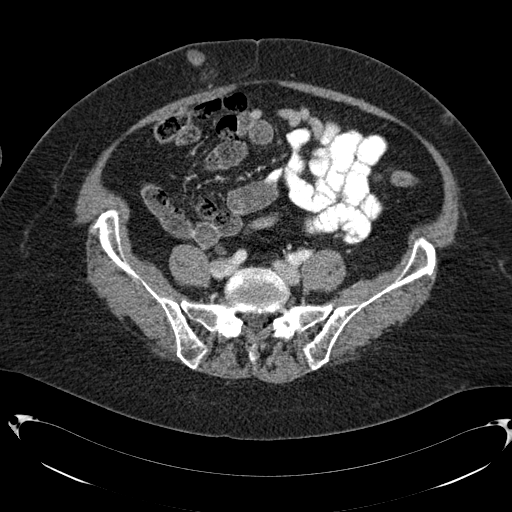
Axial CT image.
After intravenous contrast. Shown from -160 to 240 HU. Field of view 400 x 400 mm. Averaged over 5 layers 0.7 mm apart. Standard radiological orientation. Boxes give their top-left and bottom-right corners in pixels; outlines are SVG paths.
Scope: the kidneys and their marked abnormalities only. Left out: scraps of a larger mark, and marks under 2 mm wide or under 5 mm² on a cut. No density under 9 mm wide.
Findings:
This slice is roughly 4 cm below the level of the kidneys and shows no kidney.